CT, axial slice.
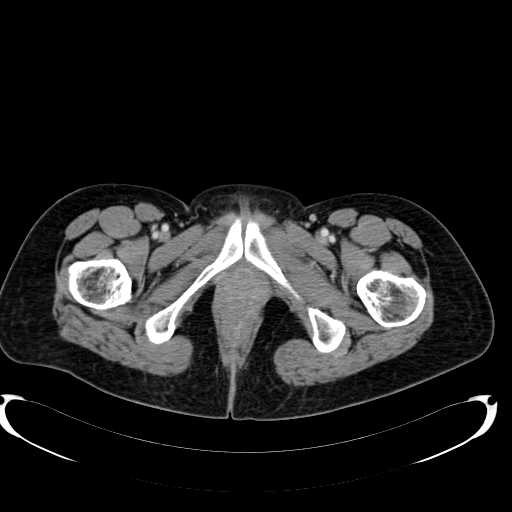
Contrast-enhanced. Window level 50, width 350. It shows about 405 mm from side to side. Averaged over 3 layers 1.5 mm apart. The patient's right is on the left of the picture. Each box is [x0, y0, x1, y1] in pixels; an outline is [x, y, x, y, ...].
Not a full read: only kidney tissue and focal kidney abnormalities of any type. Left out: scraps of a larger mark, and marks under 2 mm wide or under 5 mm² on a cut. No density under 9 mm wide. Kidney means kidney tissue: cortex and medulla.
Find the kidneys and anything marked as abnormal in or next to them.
This slice is about 22 cm below the level of the kidney and shows no kidney.